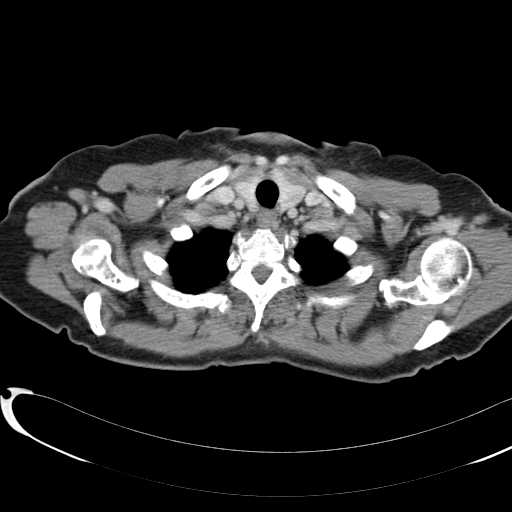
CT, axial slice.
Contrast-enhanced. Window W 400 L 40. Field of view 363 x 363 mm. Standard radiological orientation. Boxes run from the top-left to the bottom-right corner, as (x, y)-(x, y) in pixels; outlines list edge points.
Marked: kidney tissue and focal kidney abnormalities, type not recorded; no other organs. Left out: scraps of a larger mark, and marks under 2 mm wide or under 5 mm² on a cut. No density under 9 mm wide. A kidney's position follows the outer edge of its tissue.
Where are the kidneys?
This slice is about 25 cm above the level of the kidneys and shows no kidney.
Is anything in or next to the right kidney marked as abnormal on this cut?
No.
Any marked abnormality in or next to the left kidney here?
No.